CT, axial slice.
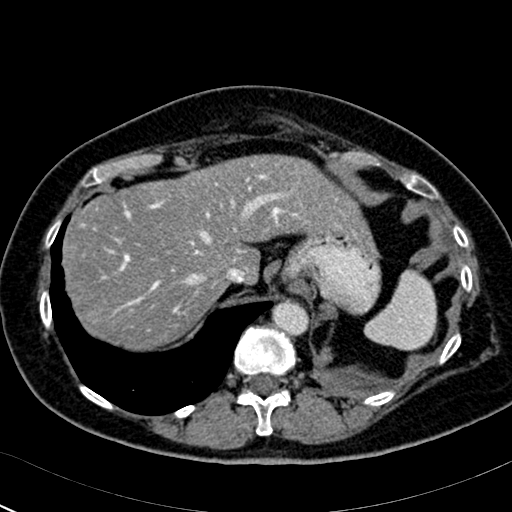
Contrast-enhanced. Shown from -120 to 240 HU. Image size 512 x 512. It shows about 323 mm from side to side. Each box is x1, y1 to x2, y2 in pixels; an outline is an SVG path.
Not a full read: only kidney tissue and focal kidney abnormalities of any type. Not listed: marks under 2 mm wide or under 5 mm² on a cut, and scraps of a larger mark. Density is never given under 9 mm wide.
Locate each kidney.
This slice is roughly 3 cm above the level of the kidneys and shows no kidney.
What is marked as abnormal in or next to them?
None.